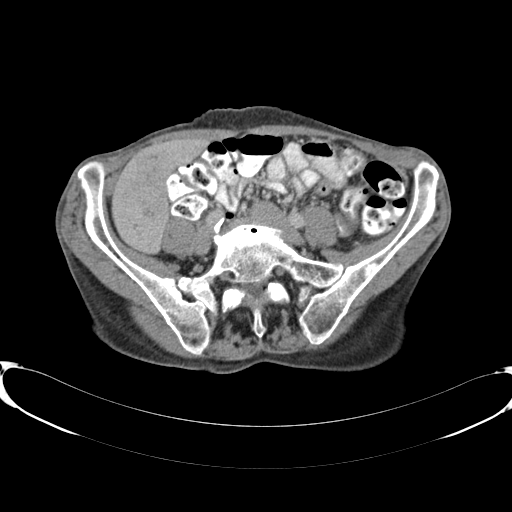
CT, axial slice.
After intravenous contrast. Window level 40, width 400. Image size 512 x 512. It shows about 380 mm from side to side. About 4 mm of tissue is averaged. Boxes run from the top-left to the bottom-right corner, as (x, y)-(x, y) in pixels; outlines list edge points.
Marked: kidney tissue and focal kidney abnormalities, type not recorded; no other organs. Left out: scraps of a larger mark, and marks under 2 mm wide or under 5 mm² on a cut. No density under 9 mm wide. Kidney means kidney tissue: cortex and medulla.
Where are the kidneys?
No kidney is on this slice, which lies roughly 4 cm below the level of the kidneys.
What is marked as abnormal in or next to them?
None.